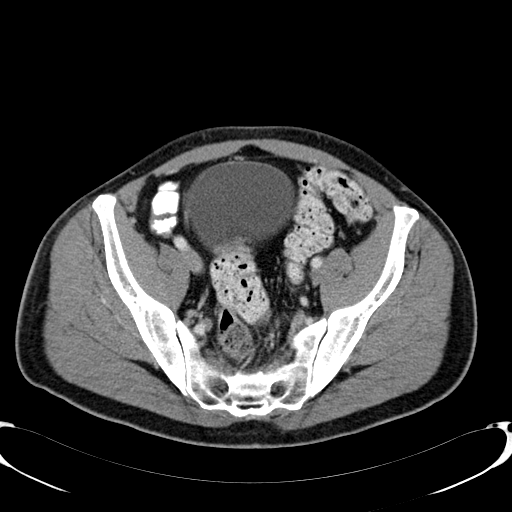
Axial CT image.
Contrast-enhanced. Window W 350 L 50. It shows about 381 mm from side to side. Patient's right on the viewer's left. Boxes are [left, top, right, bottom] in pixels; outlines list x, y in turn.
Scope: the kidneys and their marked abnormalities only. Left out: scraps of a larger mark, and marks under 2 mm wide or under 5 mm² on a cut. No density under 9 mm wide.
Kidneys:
This slice is about 13 cm below the level of the kidneys and shows no kidney.